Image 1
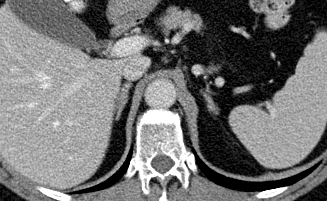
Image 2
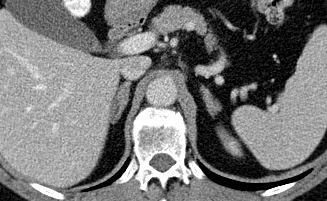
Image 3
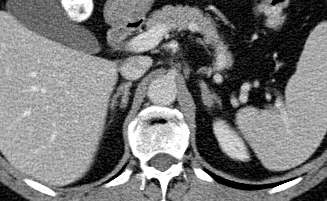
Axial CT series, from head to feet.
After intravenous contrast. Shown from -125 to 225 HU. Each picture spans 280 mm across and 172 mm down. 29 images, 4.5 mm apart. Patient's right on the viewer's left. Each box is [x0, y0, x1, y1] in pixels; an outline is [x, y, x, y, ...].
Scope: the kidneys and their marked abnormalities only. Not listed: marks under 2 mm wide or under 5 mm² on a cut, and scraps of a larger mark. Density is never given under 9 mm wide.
Left kidney: first seen on image 2. On image 3, left kidney [212, 119, 251, 163]. No lesion is marked on images 1 to 3.
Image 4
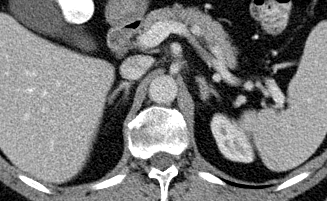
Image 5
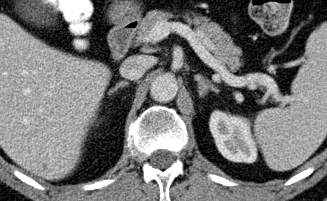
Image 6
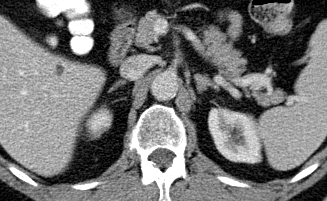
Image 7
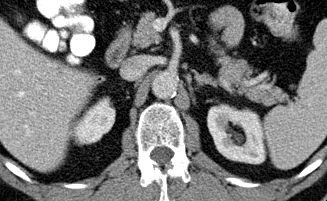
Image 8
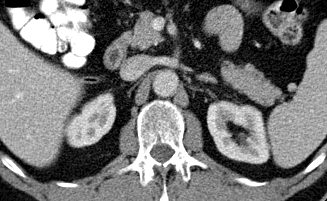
The right kidney comes into view on image 6. On image 8, right kidney [66, 91, 118, 149] and left kidney [205, 100, 270, 167]. No lesion is marked on images 4 to 8.
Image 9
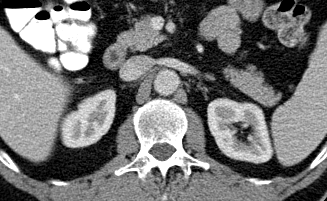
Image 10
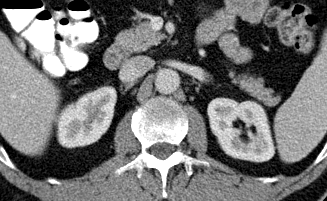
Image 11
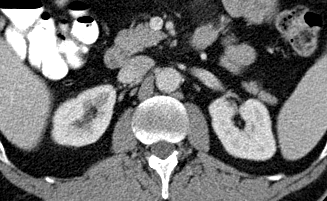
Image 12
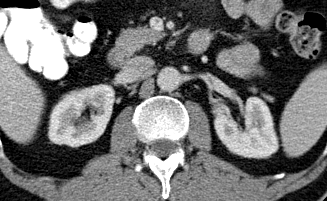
On image 10, right kidney [55, 85, 119, 150] and left kidney [205, 96, 275, 165]. No lesion is marked on images 9 to 12.
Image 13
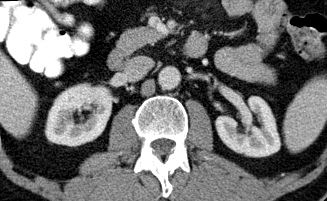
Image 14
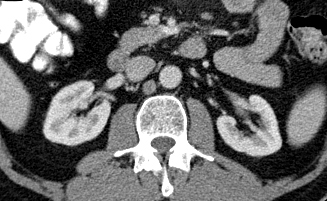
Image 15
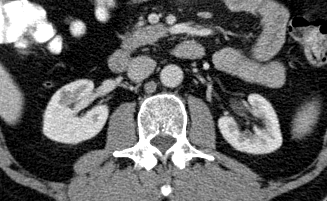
Image 15: right kidney [41, 78, 110, 145] and left kidney [217, 92, 284, 155]. The right kidney shows a lesion that goes on past image 15.
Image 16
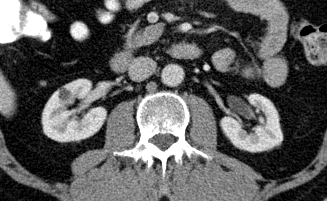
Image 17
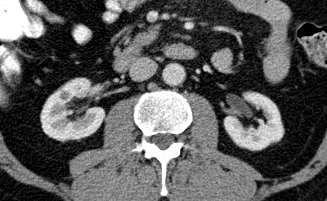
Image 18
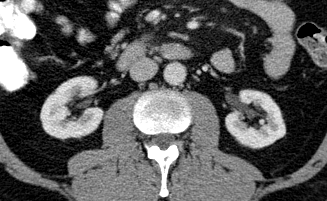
On image 18, right kidney [38, 75, 105, 140] and left kidney [224, 88, 288, 149]. Lesion of the right kidney, anterior mid portion, 14 by 12 mm, on images 15 to 17, widest on image 16 at [57, 86, 74, 103]; mean about 15 HU, lower than the kidney tissue beside it (about 130 HU).
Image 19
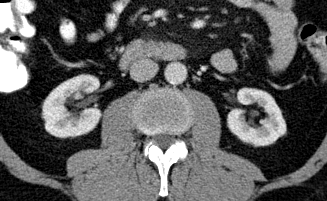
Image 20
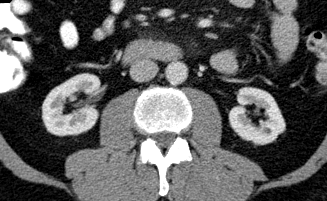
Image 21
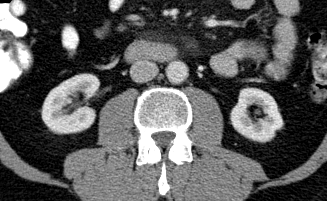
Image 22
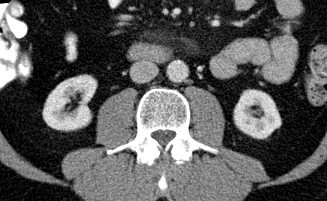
On image 22, right kidney [40, 73, 100, 132] and left kidney [232, 88, 283, 140]. Lesion of the left kidney, posterolateral lower pole, 5 by 4 mm, seen on image 20, [265, 126, 272, 134].
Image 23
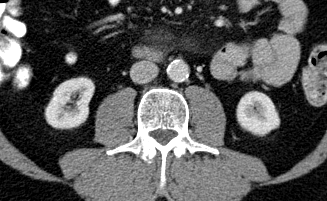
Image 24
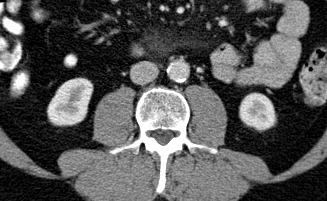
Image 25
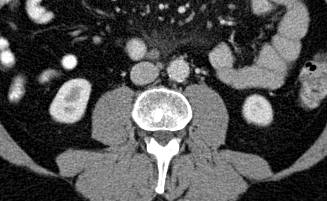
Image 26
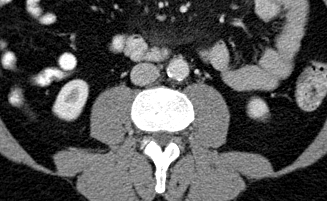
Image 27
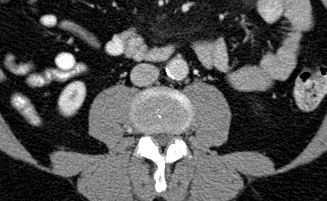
On image 24, right kidney [46, 76, 94, 127] and left kidney [239, 91, 278, 131]. Images 23 to 27: no lesion recorded. The left kidney ends on image 26.
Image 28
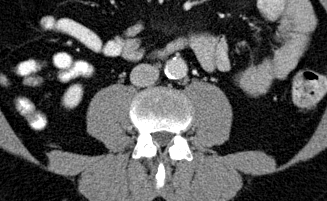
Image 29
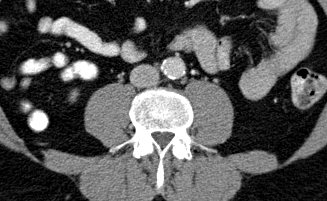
Image 28: right kidney [62, 84, 84, 109]. No lesion is marked on images 28 to 29. The right kidney ends on image 28.
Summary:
Right kidney: about 11.5 cm long, about 140 mL of kidney tissue, one marked lesion.
The left kidney measures about 12 cm from pole to pole (tissue volume about 140 mL), with one marked lesion.